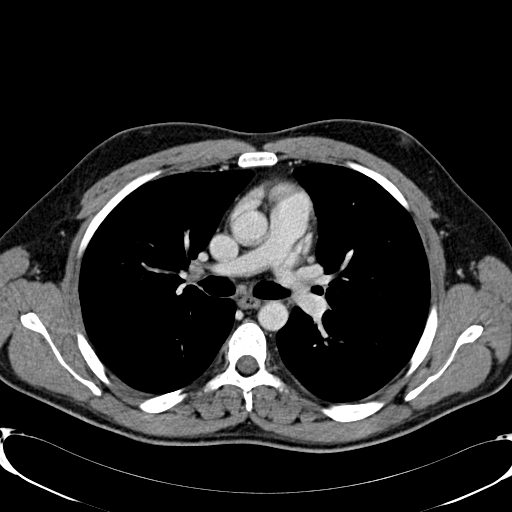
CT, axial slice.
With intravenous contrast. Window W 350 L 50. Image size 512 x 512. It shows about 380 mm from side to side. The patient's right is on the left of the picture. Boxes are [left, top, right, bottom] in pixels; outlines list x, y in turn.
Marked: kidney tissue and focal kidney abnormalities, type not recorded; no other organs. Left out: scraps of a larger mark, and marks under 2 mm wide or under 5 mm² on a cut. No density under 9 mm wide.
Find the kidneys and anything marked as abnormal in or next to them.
This slice is roughly 15 cm above the level of the kidneys and shows no kidney.